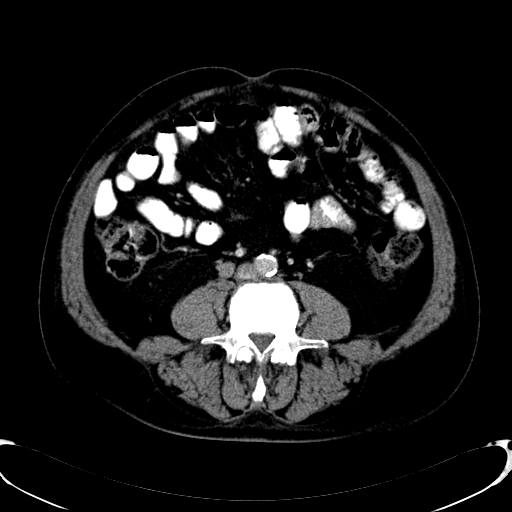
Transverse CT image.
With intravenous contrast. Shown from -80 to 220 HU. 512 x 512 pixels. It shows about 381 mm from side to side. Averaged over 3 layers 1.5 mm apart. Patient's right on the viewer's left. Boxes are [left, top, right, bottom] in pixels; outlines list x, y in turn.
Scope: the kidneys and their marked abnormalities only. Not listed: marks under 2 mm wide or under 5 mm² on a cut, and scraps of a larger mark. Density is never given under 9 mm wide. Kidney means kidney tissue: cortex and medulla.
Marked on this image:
This slice is less than 3 cm below the level of the kidneys and shows no kidney.